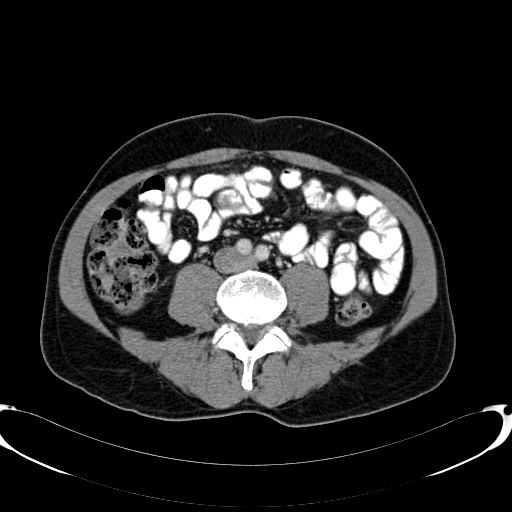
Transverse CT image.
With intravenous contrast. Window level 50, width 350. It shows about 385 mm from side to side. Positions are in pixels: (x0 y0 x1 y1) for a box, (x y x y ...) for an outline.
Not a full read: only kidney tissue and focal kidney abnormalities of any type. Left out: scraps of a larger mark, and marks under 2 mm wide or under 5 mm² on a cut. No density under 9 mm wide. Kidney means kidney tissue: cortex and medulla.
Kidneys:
No kidney is on this slice, which lies less than 3 cm below the level of the kidneys.